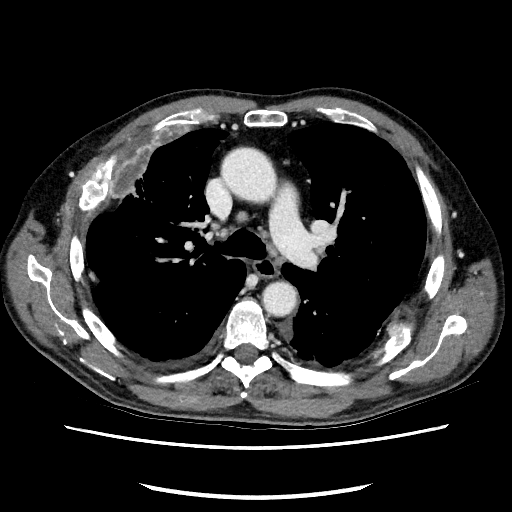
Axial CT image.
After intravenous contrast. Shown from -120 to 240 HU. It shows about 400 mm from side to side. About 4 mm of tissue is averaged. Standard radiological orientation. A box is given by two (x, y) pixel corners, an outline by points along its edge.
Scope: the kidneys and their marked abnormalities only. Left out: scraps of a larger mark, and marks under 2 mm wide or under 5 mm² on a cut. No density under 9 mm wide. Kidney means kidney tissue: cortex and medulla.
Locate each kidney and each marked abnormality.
This slice is about 15 cm above the level of the kidneys and shows no kidney.